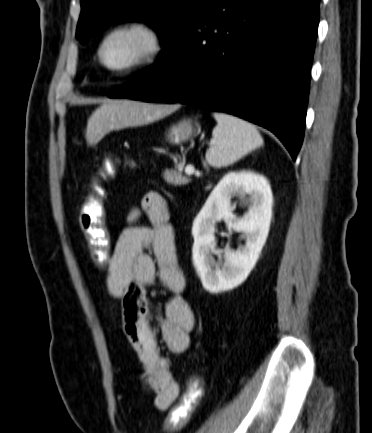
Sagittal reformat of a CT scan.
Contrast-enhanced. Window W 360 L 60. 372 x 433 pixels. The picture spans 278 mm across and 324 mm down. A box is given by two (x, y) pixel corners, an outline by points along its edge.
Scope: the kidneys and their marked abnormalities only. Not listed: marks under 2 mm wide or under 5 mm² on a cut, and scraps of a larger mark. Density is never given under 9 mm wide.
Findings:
The left renal parenchyma is at (189, 169)-(275, 296).
[{"finding": "focal abnormality", "kidney": "left", "notes": "smaller than 5 mm in this plane", "location": "(258, 252)-(265, 259)"}]